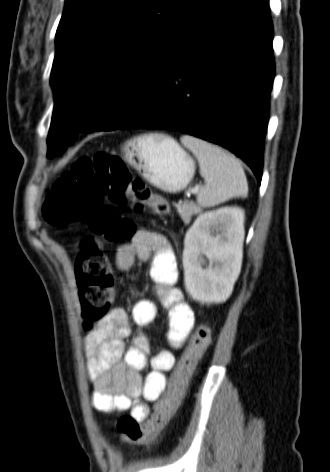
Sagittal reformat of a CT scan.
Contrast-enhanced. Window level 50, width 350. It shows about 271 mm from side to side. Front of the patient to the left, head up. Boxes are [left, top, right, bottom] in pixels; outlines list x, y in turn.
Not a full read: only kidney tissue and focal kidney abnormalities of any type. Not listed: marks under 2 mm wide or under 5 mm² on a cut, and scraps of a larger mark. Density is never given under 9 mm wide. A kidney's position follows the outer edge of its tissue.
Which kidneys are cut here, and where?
The left renal parenchyma is at [180, 205, 247, 306].
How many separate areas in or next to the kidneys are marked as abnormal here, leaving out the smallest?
None.
The left kidney shows no marked abnormality here.